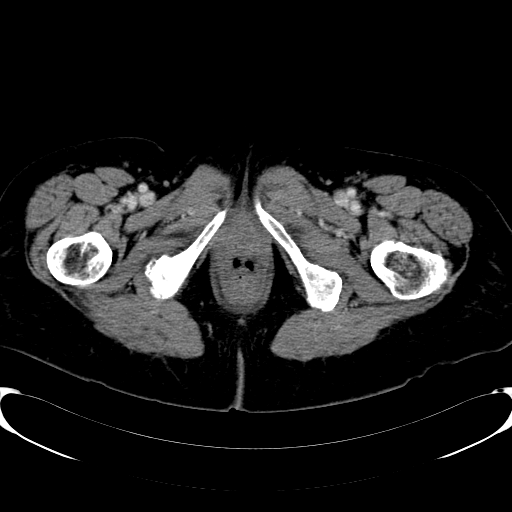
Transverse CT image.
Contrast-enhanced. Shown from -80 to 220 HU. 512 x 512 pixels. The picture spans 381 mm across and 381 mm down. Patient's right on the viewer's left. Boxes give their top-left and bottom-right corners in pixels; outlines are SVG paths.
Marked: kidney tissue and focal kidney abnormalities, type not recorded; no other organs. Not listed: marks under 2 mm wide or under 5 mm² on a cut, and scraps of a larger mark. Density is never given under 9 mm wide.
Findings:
This slice is roughly 18 cm below the level of the kidneys and shows no kidney.